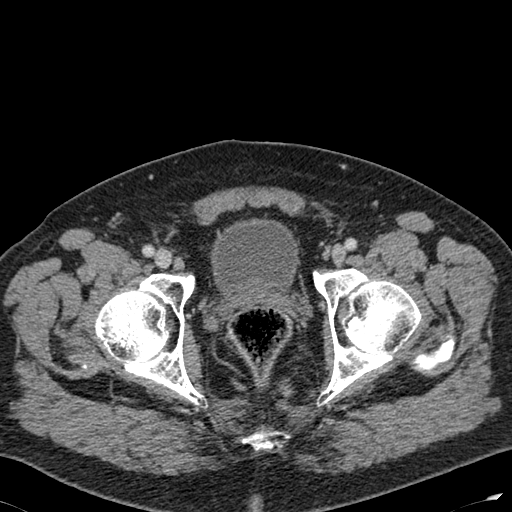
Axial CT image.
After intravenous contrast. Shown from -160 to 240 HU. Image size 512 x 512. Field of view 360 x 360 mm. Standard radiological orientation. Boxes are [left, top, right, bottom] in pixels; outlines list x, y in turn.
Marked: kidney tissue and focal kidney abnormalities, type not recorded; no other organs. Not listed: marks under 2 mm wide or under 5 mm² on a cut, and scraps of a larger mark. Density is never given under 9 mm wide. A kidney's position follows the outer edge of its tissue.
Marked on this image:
This slice is about 18 cm below the level of the kidneys and shows no kidney.